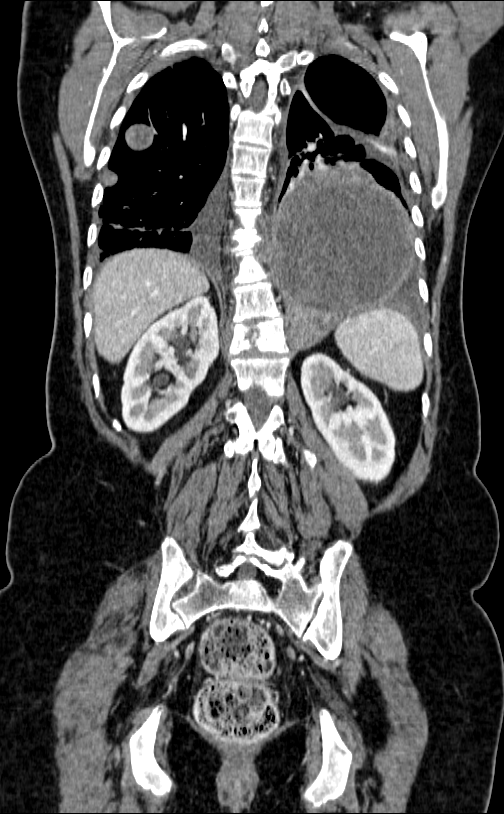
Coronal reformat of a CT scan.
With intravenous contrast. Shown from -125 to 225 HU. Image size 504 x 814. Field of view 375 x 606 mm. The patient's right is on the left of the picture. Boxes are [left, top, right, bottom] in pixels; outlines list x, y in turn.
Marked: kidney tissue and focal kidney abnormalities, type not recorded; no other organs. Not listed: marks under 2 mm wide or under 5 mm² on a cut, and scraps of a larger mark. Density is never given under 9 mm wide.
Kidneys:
Right kidney tissue: outline [196, 296, 206, 296, 217, 315, 217, 344, 219, 348, 215, 362, 209, 366, 205, 379, 190, 394, 190, 397, 187, 400, 186, 405, 178, 413, 166, 421, 160, 429, 157, 431, 149, 431, 147, 433, 137, 433, 135, 431, 132, 431, 125, 423, 122, 415, 121, 391, 124, 382, 123, 375, 130, 360, 133, 349, 137, 341, 151, 326, 152, 323, 172, 312, 176, 308, 183, 306]. Left kidney tissue: outline [314, 353, 324, 353, 333, 359, 348, 373, 352, 375, 357, 381, 361, 381, 364, 383, 378, 397, 382, 405, 382, 408, 392, 427, 395, 439, 395, 450, 392, 468, 386, 475, 384, 480, 380, 482, 364, 482, 361, 480, 339, 460, 335, 455, 333, 449, 320, 433, 315, 423, 313, 414, 304, 397, 301, 383, 302, 364, 305, 359].
No focal abnormality is marked in either kidney on this image.